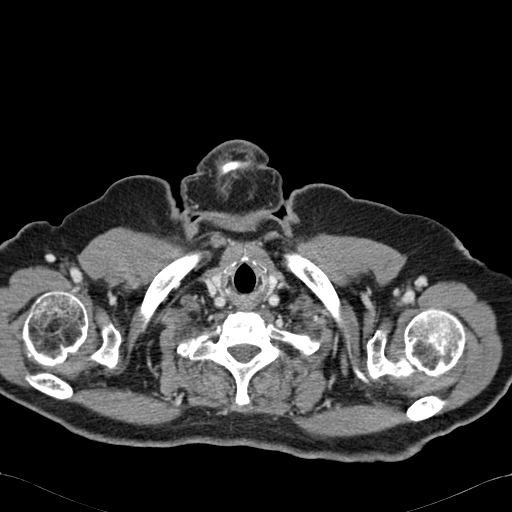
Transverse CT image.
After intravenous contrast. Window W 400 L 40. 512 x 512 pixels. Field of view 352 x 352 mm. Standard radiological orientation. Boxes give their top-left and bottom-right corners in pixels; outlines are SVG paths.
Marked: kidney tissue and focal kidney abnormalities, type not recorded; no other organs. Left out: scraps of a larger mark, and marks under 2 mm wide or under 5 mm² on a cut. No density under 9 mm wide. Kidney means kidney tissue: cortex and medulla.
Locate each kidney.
This slice is roughly 26 cm above the level of the kidney and shows no kidney.
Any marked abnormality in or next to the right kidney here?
No.
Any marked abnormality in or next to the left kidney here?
No.